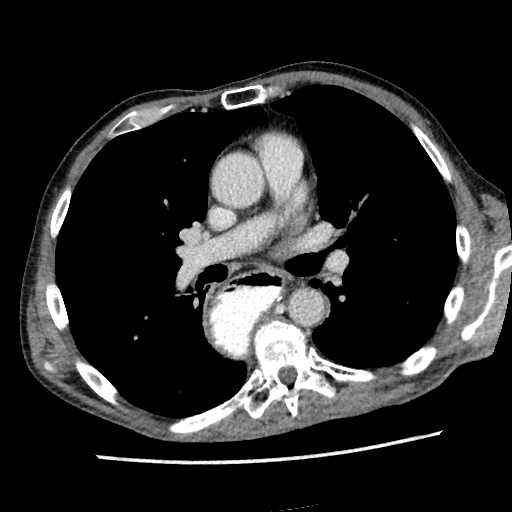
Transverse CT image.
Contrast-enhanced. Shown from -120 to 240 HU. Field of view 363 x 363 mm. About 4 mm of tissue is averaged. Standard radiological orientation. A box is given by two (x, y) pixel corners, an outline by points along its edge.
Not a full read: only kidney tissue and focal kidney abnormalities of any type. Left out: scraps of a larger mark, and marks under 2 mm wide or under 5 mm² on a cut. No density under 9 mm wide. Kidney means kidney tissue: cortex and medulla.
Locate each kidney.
No kidney is on this slice, which lies about 10 cm above the level of the kidneys.
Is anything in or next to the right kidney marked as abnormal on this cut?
No.
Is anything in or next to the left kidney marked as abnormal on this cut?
No.